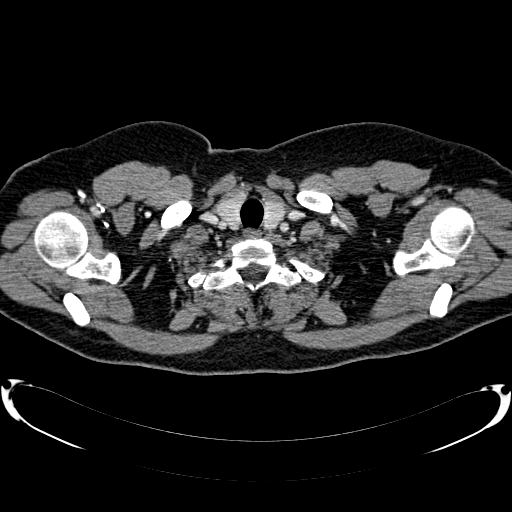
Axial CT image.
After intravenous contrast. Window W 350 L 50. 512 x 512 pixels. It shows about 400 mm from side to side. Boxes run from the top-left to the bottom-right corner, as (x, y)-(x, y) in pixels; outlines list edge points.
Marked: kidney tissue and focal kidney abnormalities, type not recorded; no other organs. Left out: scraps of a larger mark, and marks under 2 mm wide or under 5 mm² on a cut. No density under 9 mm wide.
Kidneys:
This slice is roughly 29 cm above the level of the kidneys and shows no kidney.